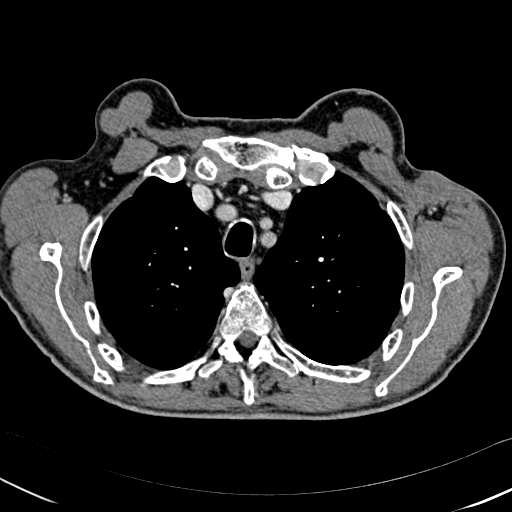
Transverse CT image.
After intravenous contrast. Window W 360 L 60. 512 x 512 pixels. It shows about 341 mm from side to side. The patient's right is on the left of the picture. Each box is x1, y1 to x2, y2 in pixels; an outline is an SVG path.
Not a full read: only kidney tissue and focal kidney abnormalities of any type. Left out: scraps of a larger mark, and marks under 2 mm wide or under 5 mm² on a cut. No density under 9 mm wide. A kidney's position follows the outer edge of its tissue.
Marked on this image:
This slice is about 20 cm above the level of the kidneys and shows no kidney.